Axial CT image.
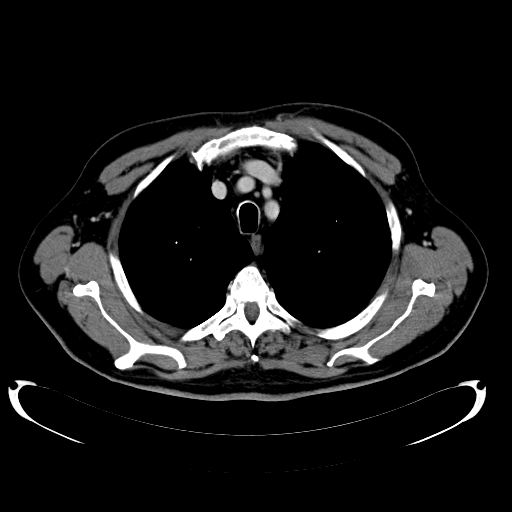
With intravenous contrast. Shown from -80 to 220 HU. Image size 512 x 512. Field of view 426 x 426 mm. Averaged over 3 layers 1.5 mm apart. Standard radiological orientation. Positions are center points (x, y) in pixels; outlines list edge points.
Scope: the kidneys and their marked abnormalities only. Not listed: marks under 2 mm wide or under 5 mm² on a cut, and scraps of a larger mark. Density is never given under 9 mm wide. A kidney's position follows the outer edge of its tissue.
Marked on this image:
No kidney is on this slice, which lies roughly 22 cm above the level of the kidneys.